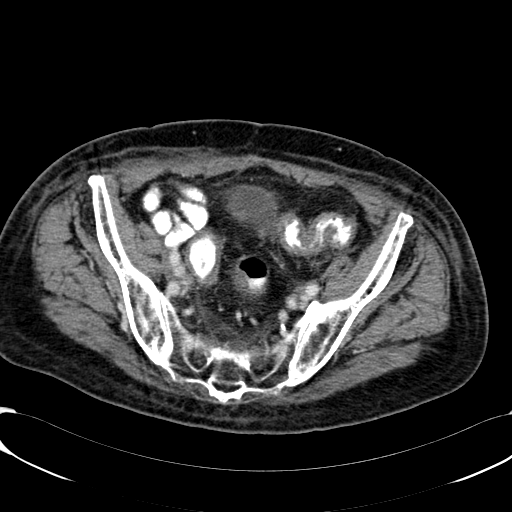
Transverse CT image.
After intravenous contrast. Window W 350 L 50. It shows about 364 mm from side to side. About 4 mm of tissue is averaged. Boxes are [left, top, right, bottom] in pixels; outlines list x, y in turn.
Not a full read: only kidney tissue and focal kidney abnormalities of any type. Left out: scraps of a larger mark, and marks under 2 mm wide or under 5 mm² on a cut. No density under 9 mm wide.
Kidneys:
No kidney is on this slice, which lies about 9 cm below the level of the kidneys.